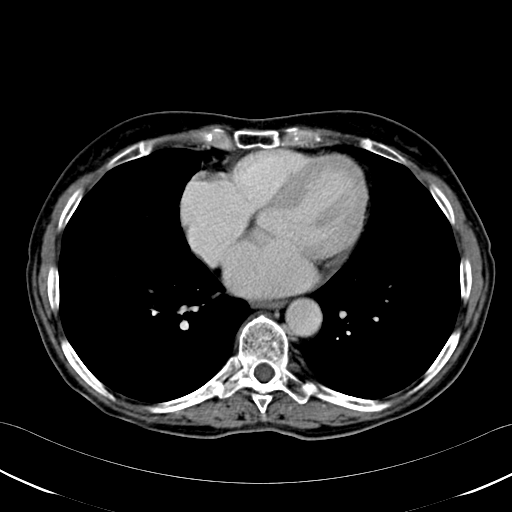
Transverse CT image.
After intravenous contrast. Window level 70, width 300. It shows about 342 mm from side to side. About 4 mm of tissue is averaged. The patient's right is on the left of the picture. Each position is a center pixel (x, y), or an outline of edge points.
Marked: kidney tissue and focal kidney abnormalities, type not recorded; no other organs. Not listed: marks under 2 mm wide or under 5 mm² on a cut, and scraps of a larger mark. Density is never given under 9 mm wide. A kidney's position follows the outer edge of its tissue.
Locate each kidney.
The slice lies above the level of the kidneys, by roughly 10 cm; no kidney tissue is cut.
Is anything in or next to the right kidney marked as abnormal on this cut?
No.
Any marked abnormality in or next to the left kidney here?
No.